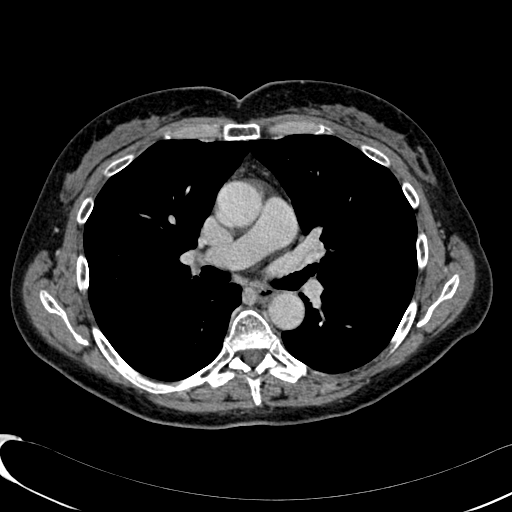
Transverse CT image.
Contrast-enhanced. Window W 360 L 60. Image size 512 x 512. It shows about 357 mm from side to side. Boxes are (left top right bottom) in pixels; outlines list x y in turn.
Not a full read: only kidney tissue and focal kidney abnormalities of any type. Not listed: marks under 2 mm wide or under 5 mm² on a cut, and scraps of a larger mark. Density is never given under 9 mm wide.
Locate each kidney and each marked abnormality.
This slice is about 15 cm above the level of the kidneys and shows no kidney.